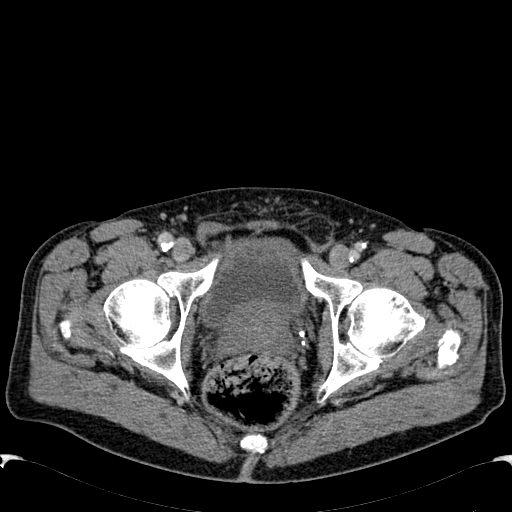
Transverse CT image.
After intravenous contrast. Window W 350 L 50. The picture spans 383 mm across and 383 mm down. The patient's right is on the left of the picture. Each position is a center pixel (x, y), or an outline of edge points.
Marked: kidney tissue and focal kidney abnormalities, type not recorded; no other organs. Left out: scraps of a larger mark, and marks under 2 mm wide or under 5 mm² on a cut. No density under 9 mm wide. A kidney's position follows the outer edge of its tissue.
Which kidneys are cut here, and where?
This slice is roughly 18 cm below the level of the kidneys and shows no kidney.
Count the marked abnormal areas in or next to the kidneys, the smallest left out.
None.